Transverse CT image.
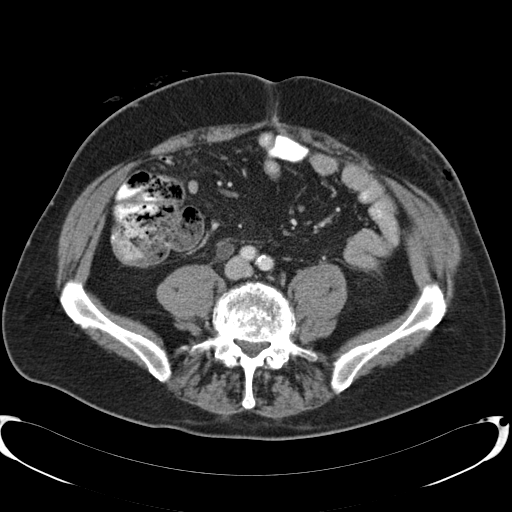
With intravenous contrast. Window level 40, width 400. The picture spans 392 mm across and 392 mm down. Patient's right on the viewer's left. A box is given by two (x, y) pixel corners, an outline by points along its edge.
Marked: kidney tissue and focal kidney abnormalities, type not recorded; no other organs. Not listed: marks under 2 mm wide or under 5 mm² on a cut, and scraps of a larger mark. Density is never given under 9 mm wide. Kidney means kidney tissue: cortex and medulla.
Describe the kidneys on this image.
This slice is less than 3 cm below the level of the kidneys and shows no kidney.